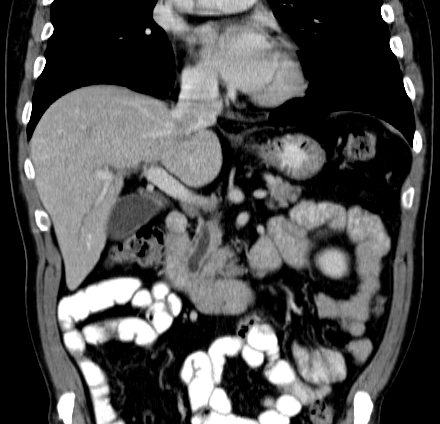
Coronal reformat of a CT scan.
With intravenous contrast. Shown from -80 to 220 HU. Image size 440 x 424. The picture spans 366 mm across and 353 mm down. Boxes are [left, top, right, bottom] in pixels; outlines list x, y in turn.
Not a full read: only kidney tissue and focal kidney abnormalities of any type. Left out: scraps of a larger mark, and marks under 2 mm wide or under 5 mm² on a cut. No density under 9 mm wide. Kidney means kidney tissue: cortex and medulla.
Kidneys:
The right kidney is not seen on this cut. Left kidney tissue: [315, 248, 350, 278].
The left kidney shows no marked focal abnormality here.